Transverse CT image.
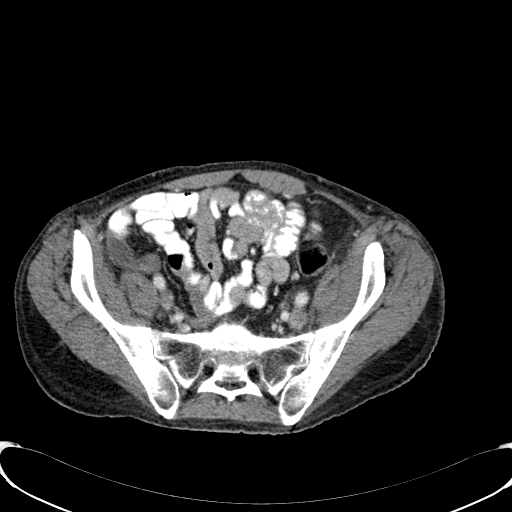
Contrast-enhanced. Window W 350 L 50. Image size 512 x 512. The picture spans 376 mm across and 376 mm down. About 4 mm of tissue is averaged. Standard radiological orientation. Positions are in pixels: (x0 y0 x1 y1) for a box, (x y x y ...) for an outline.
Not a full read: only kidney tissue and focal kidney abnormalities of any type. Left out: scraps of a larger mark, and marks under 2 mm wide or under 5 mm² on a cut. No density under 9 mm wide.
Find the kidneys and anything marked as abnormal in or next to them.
This slice is about 9 cm below the level of the kidneys and shows no kidney.